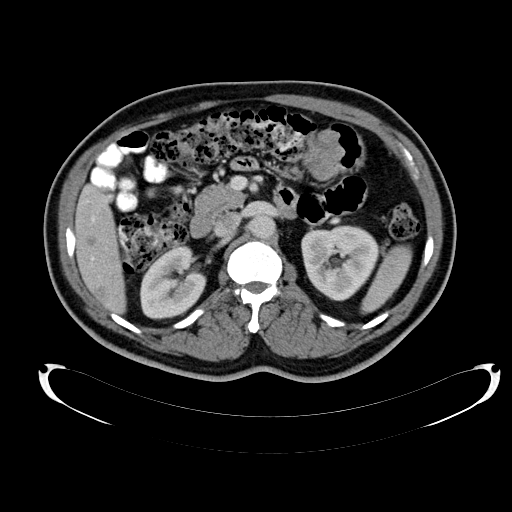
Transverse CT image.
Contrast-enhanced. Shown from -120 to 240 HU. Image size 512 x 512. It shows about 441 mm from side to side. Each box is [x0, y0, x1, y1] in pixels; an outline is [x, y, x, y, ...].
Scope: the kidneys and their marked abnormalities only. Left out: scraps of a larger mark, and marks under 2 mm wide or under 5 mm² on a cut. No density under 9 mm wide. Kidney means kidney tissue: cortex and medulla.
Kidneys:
Right kidney tissue: [138, 245, 207, 321], cut through its middle third. Left kidney tissue: [300, 224, 380, 303].
No focal abnormality is recorded in the right kidney on this cut.